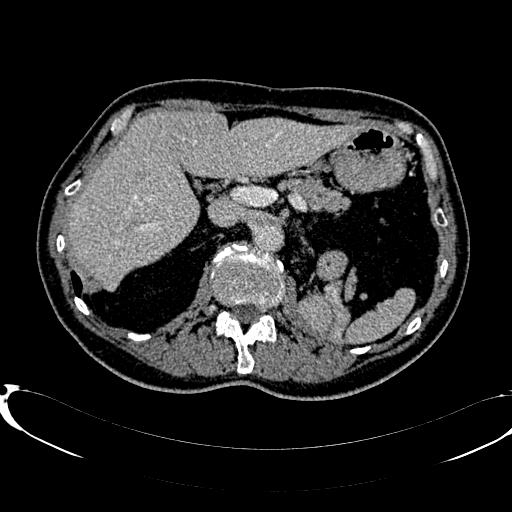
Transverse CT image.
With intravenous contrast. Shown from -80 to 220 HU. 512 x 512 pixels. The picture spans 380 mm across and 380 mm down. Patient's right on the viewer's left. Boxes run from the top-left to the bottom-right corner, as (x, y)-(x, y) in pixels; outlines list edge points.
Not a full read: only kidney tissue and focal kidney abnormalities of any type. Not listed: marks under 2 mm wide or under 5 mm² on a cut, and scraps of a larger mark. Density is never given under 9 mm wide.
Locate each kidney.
No kidney is on this slice, which lies less than 3 cm above the level of the kidney.
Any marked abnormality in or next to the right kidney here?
No.
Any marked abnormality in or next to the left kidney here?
No.